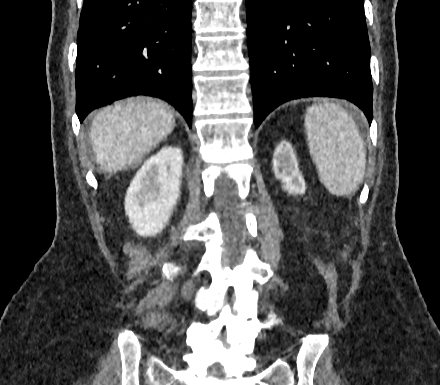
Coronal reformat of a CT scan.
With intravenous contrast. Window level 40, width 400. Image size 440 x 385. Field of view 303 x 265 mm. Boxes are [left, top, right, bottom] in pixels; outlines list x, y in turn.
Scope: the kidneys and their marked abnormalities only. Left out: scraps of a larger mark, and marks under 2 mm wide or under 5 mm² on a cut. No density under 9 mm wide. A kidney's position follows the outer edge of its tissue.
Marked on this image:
Right kidney tissue: outline [164, 147, 173, 147, 179, 150, 182, 154, 183, 166, 179, 192, 173, 200, 169, 220, 166, 224, 159, 231, 153, 231, 149, 237, 141, 237, 138, 229, 134, 227, 132, 224, 124, 202, 128, 192, 128, 188, 135, 176, 146, 163, 147, 160, 155, 156]. Left kidney tissue: outline [282, 141, 287, 141, 290, 143, 291, 149, 296, 158, 299, 174, 305, 180, 304, 189, 299, 193, 288, 190, 284, 184, 273, 173, 273, 158, 279, 144].
No focal abnormality is marked in either kidney on this image.